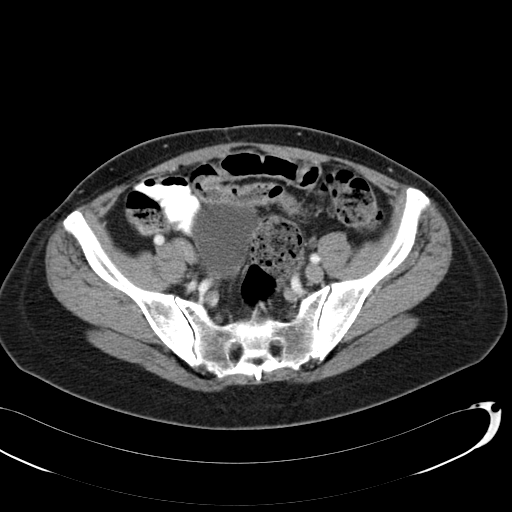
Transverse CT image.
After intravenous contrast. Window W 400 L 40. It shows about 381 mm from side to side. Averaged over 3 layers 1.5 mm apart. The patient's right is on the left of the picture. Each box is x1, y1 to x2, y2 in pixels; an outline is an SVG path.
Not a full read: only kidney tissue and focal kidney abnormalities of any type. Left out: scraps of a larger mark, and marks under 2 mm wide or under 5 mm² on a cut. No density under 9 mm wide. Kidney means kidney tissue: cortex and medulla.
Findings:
This slice is roughly 8 cm below the level of the kidneys and shows no kidney.